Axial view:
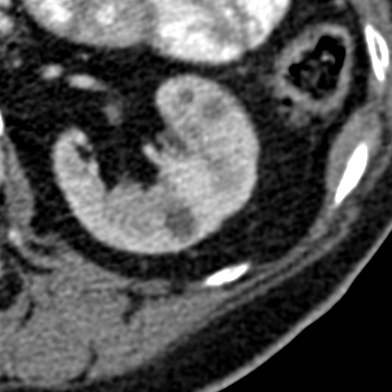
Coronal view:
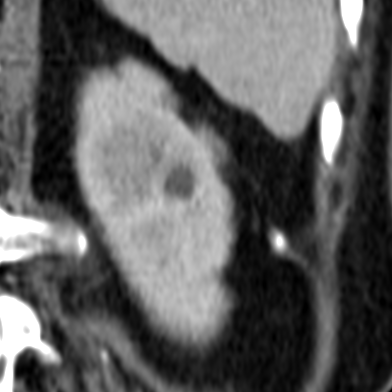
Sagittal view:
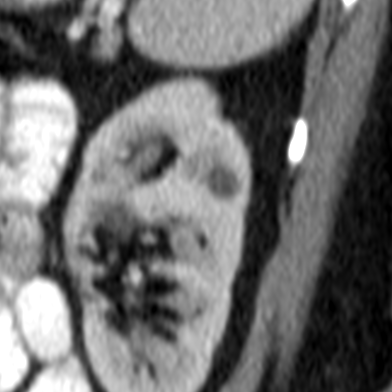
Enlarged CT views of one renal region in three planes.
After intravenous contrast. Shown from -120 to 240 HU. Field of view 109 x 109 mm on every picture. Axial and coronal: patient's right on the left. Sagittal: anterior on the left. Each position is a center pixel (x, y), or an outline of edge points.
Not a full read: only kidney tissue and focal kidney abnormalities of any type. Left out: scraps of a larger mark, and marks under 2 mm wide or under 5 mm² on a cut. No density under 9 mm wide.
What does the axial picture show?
Left kidney tissue: outline (186, 75) (207, 78) (214, 83) (251, 122) (254, 135) (258, 139) (256, 188) (233, 218) (223, 221) (202, 242) (196, 243) (188, 250) (133, 252) (116, 247) (94, 235) (67, 205) (60, 189) (60, 179) (55, 172) (55, 149) (58, 143) (70, 133) (74, 134) (74, 148) (82, 166) (88, 172) (98, 175) (105, 182) (126, 182) (131, 177) (158, 179) (161, 176) (159, 163) (164, 158) (175, 157) (178, 154) (178, 147) (174, 143) (173, 125) (157, 102) (157, 90) (165, 80) (174, 80), cut through its mid portion.
- The left kidney has a focal lesion of 1.0 x 0.9 cm, posterior part, at center (179, 222).
- Left renal focal lesion, at center (185, 97); under 5 mm on this cut.
- Focal lesion of the left kidney, at center (213, 110); seen only at its margin on this cut.
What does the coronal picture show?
Left kidney tissue: outline (134, 59) (153, 70) (153, 73) (166, 88) (171, 105) (178, 116) (191, 128) (203, 131) (215, 142) (221, 154) (222, 178) (228, 193) (231, 213) (231, 236) (227, 263) (223, 274) (223, 288) (227, 299) (227, 308) (220, 325) (207, 337) (198, 338) (185, 332) (176, 332) (147, 309) (137, 290) (123, 274) (106, 243) (104, 226) (93, 215) (78, 174) (75, 154) (80, 124) (81, 94) (94, 76) (114, 74) (123, 62).
- Left renal focal lesion, at center (98, 226); under 5 mm on this cut.
- The left kidney has a focal lesion of 1.1 x 0.9 cm, lateral mid portion, at center (179, 181).
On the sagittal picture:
Left kidney tissue: outline (178, 78) (197, 79) (211, 90) (217, 101) (221, 117) (238, 133) (249, 154) (250, 194) (240, 247) (240, 258) (230, 292) (230, 308) (225, 328) (221, 333) (210, 367) (203, 383) (196, 391) (106, 391) (100, 383) (99, 376) (88, 360) (85, 350) (83, 320) (86, 301) (90, 300) (100, 308) (108, 309) (116, 328) (119, 330) (147, 331) (164, 341) (170, 339) (174, 334) (177, 319) (176, 313) (171, 307) (173, 287) (169, 275) (169, 252) (172, 236) (162, 229) (140, 226) (139, 220) (131, 216) (121, 206) (106, 205) (99, 210) (98, 213) (104, 221) (102, 229) (81, 262) (74, 265) (69, 257) (66, 219) (71, 210) (81, 164) (88, 144) (96, 133) (134, 99) (153, 88).
- Focal lesion of the left kidney, at center (98, 178); under 5 mm on this cut.
- Focal lesion of the left kidney, anterior mid portion, 1.2 x 0.9 cm, at center (118, 220).
- 1.2 x 0.8 cm focal lesion of the left kidney, posterior mid portion, at center (222, 179).
Axial center (179, 222), coronal center (179, 181) and sagittal center (222, 179) show the same focal lesion: left kidney, posterior mid portion, 9 x 9 x 11 mm (transverse x AP x craniocaudal).